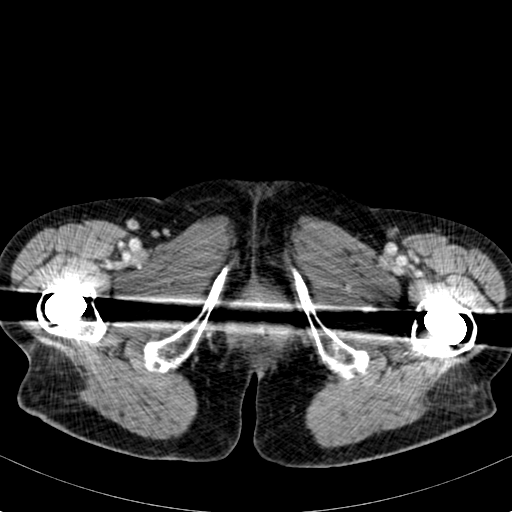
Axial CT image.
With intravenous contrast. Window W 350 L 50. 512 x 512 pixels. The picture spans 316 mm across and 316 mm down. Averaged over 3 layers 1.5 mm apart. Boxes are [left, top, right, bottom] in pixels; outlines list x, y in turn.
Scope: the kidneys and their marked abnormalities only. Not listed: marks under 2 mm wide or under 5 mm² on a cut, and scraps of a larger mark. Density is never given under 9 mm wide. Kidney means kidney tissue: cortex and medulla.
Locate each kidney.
No kidney is on this slice, which lies about 22 cm below the level of the kidneys.
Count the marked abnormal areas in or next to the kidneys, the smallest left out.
None.